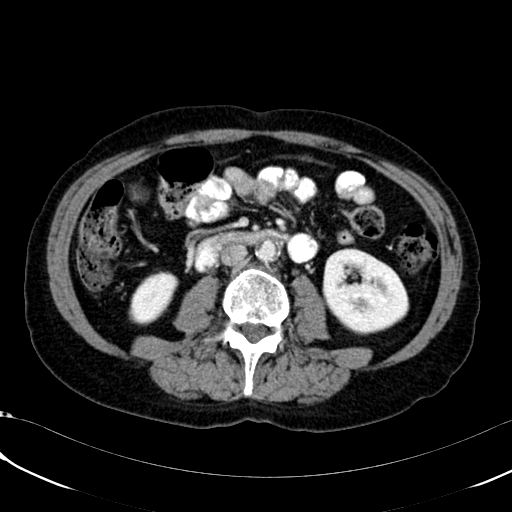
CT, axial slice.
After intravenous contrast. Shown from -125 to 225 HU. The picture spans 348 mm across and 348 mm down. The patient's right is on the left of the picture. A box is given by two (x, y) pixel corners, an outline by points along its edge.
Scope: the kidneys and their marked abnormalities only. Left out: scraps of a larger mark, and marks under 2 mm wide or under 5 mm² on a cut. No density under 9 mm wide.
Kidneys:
Right kidney (129, 272)-(179, 325), cut through its lower pole. Left kidney (321, 246)-(410, 334), at the level of its lower pole.
No abnormality is recorded in either kidney on this cut.